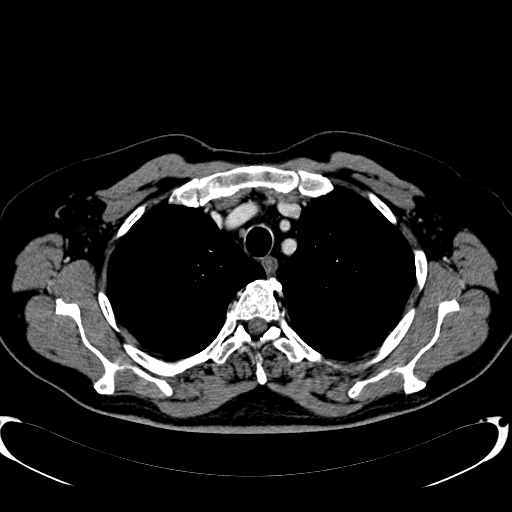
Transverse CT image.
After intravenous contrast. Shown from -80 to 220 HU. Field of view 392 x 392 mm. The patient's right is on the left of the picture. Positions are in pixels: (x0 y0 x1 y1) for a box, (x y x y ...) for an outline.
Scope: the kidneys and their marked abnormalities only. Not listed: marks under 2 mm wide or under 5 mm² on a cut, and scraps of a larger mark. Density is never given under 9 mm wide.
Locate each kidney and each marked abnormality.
No kidney is on this slice, which lies about 22 cm above the level of the kidneys.